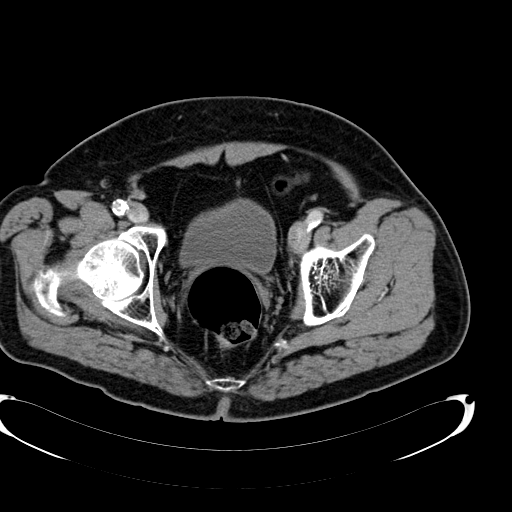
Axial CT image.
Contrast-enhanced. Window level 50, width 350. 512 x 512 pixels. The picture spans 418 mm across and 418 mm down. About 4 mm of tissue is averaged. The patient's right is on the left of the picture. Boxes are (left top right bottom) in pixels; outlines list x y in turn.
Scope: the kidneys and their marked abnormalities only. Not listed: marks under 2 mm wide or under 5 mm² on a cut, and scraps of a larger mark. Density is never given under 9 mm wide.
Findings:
No kidney is on this slice, which lies roughly 13 cm below the level of the kidneys.